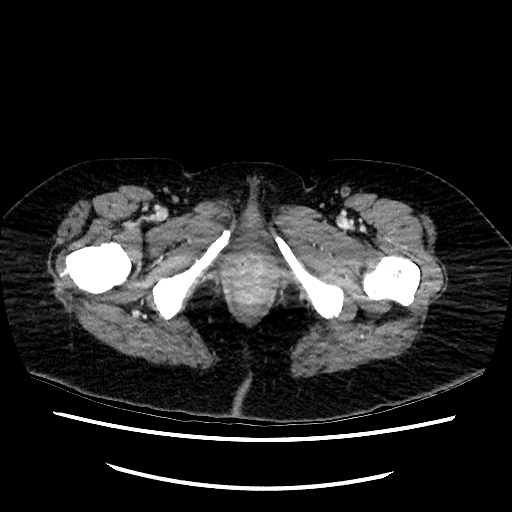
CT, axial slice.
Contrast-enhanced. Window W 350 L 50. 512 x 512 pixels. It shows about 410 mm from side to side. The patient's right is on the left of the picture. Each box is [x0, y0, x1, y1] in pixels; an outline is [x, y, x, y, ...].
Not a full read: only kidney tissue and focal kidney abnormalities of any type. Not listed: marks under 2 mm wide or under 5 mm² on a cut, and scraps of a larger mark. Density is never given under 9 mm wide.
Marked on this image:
The slice lies below the level of the kidneys, by about 18 cm; no kidney tissue is cut.